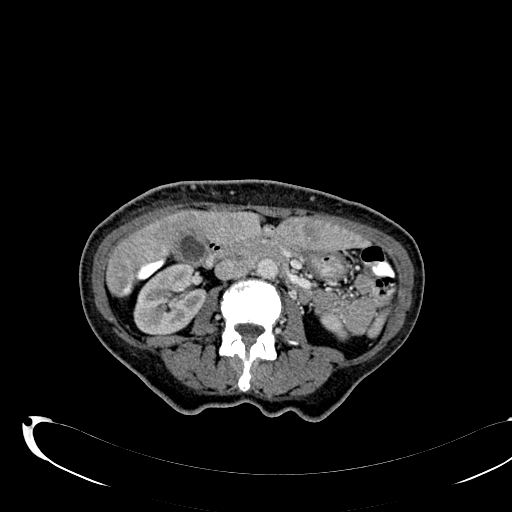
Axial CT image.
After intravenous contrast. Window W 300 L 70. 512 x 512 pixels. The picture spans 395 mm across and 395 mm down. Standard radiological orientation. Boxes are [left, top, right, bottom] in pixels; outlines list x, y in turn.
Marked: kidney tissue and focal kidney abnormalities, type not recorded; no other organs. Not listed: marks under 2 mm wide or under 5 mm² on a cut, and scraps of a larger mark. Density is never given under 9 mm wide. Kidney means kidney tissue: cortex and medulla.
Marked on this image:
The right renal parenchyma is at [133, 263, 209, 335], at the level of its mid portion. Left kidney [320, 313, 348, 342], cut through its lower pole.
No focal abnormality is marked in either kidney on this image.